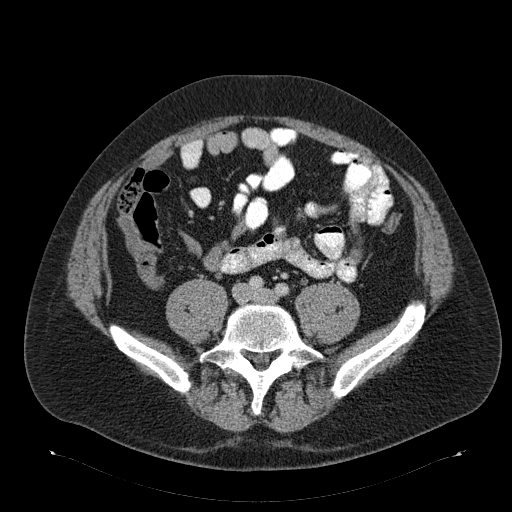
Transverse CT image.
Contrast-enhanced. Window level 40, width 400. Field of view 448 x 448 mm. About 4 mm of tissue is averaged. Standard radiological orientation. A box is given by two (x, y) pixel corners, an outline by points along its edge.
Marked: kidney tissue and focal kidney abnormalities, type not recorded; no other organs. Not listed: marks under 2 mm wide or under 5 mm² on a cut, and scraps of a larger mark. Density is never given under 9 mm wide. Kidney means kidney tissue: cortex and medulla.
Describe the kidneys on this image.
No kidney is on this slice, which lies about 6 cm below the level of the kidneys.